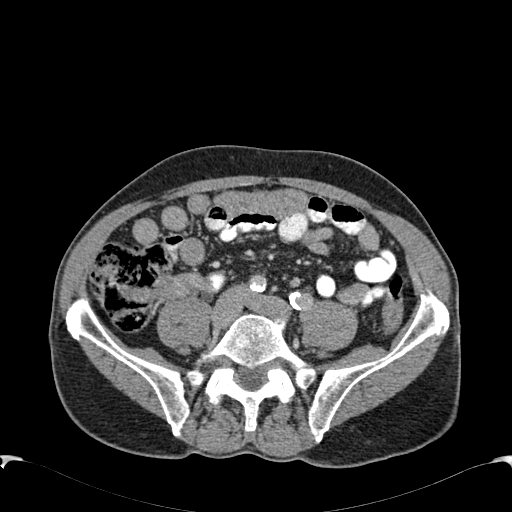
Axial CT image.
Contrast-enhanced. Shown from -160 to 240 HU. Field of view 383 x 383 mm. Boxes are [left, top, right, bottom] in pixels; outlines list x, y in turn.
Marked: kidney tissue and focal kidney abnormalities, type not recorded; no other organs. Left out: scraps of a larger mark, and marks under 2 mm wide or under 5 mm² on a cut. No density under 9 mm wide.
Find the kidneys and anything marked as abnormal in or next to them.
No kidney is on this slice, which lies roughly 5 cm below the level of the kidneys.